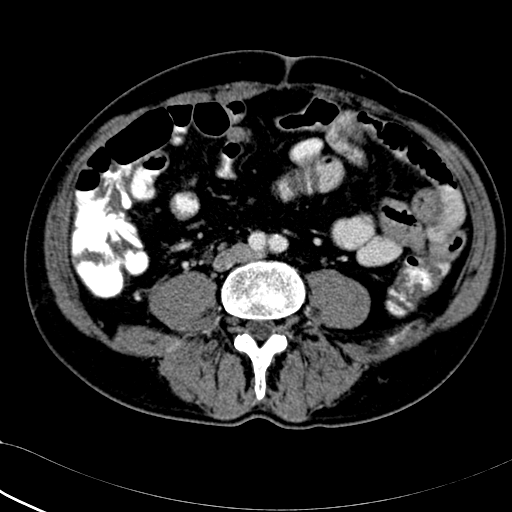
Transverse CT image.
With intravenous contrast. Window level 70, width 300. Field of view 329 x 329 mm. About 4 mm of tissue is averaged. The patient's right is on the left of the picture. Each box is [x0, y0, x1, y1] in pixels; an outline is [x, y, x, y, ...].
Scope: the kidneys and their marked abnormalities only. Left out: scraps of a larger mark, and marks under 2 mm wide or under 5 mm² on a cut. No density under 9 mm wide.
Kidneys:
The slice lies below the level of the kidney, by less than 3 cm; no kidney tissue is cut.